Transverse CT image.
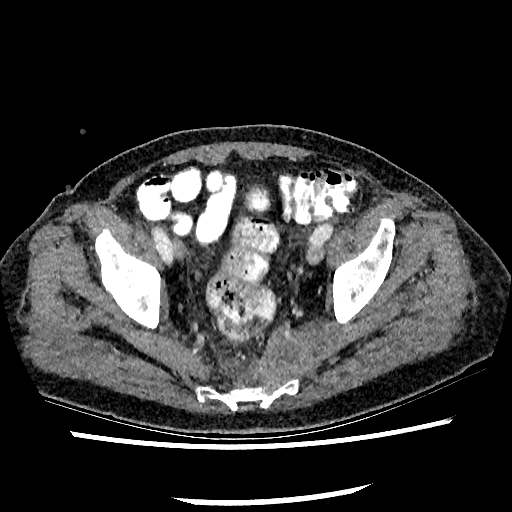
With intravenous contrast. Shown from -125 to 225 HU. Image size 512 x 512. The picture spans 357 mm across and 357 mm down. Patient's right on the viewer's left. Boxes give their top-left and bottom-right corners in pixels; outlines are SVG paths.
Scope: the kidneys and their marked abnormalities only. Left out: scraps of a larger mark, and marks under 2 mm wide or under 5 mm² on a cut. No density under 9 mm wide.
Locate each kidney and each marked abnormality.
The slice lies below the level of the kidneys, by roughly 8 cm; no kidney tissue is cut.